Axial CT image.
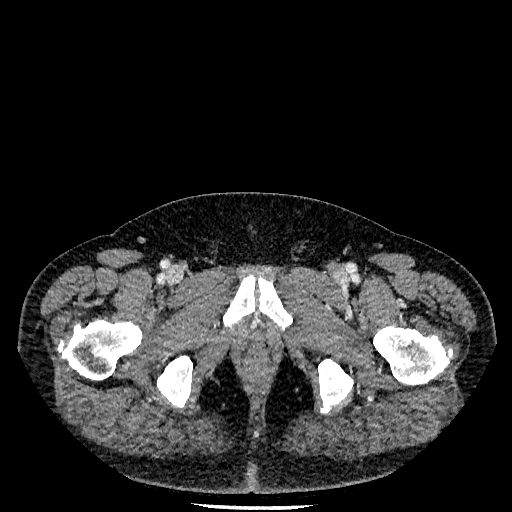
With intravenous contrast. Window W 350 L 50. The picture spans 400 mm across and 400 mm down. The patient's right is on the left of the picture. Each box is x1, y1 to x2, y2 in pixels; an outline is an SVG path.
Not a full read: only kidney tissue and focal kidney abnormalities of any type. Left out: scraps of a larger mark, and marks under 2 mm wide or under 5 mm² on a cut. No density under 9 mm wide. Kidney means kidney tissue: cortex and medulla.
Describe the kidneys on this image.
No kidney is on this slice, which lies roughly 19 cm below the level of the kidney.